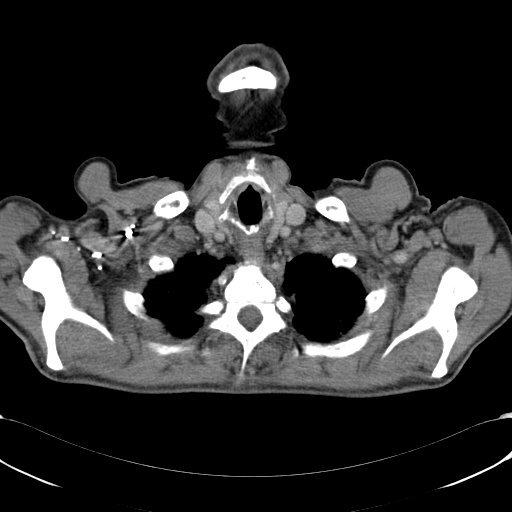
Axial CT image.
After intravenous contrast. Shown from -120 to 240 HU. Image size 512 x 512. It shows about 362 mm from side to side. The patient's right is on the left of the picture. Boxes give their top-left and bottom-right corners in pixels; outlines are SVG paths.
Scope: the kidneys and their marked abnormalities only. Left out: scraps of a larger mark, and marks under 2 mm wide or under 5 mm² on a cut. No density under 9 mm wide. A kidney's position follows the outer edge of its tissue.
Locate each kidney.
This slice is roughly 28 cm above the level of the kidneys and shows no kidney.
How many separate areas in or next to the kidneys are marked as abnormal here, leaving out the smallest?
None.